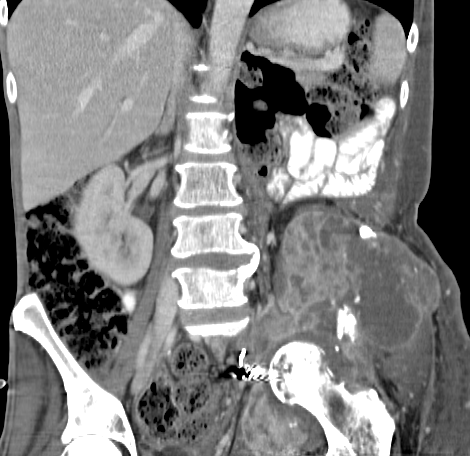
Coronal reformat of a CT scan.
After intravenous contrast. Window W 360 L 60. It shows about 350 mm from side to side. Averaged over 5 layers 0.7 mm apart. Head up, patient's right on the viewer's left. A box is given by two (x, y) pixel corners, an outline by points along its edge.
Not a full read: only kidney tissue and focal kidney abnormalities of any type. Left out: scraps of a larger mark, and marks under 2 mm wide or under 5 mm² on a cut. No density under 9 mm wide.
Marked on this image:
Right kidney tissue: outline (108, 165) (118, 166) (125, 176) (125, 208) (134, 218) (139, 218) (144, 222) (151, 229) (153, 236) (152, 254) (149, 267) (146, 273) (138, 281) (131, 284) (120, 283) (113, 280) (107, 274) (96, 268) (91, 262) (85, 249) (78, 240) (78, 208) (83, 199) (86, 189) (96, 173) (102, 167). The left kidney is not seen on this cut.
The right kidney shows no marked focal abnormality here.